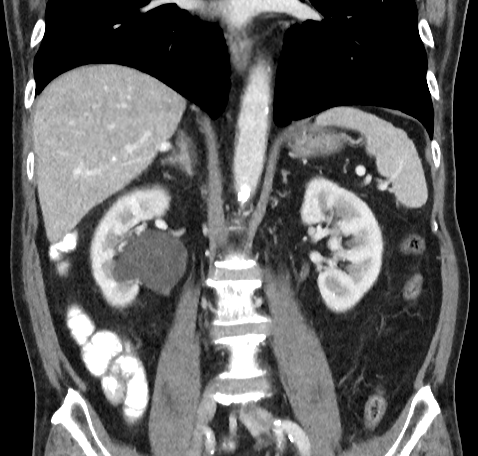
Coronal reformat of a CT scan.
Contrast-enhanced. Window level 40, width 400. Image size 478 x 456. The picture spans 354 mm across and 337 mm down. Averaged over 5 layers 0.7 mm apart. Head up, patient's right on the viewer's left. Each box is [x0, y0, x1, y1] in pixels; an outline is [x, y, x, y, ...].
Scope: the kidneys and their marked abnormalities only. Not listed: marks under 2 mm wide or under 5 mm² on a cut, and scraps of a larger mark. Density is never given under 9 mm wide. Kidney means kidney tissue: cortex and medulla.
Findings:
Right kidney tissue: [88, 186, 170, 310]. The left renal parenchyma is at [299, 176, 385, 316].
No abnormality is recorded in either kidney on this cut.